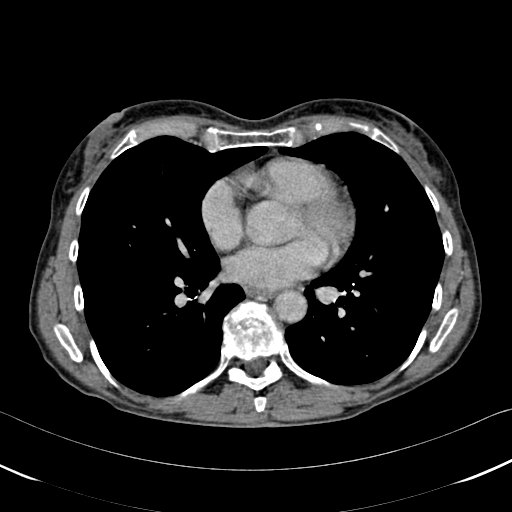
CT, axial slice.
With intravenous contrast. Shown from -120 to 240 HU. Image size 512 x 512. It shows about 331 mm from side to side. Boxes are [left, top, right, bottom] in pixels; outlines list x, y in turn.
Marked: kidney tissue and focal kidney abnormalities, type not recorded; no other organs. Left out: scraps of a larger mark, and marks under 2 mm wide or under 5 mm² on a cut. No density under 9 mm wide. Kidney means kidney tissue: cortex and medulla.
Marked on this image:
This slice is roughly 11 cm above the level of the kidneys and shows no kidney.